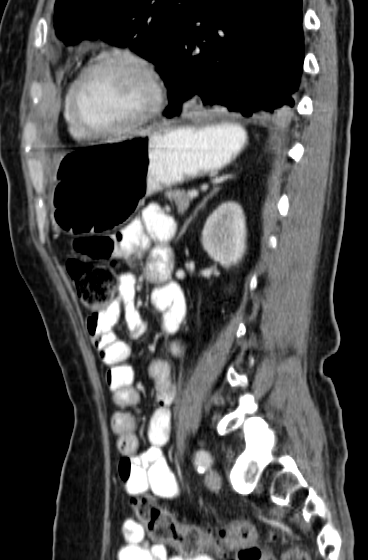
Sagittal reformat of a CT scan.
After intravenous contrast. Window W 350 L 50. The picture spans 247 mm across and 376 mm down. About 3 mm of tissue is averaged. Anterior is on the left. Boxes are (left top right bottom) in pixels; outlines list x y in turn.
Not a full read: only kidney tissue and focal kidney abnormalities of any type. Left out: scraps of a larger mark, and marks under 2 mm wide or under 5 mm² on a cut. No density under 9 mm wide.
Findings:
Left kidney (200 200 248 270).
Left renal abnormality, at (227 286 234 292); seen only at its margin on this cut.